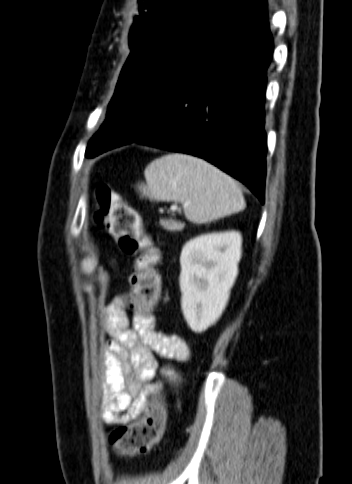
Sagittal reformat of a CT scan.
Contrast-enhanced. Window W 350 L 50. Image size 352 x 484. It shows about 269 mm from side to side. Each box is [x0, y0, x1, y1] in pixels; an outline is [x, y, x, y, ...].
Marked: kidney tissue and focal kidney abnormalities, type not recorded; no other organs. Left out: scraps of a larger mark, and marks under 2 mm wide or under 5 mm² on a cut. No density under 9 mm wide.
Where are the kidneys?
The left renal parenchyma is at [178, 229, 244, 335].
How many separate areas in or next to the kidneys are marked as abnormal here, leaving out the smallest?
None.
No focal abnormality is marked in the left kidney on this image.